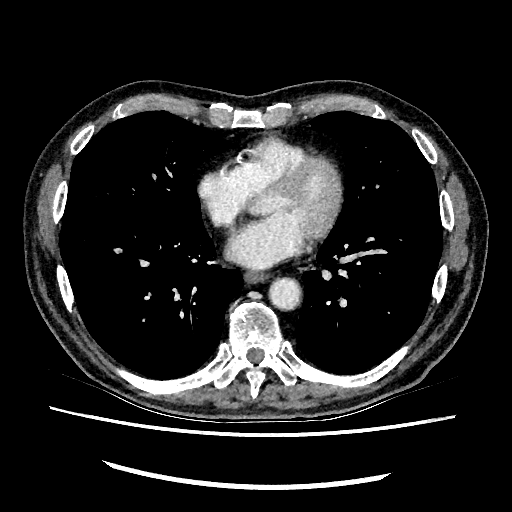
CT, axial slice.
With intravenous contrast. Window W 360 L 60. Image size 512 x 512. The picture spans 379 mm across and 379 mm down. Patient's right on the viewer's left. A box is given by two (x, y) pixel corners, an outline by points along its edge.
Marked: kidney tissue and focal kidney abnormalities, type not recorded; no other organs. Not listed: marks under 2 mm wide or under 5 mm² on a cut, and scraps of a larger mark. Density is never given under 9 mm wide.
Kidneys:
No kidney is on this slice, which lies roughly 11 cm above the level of the kidneys.